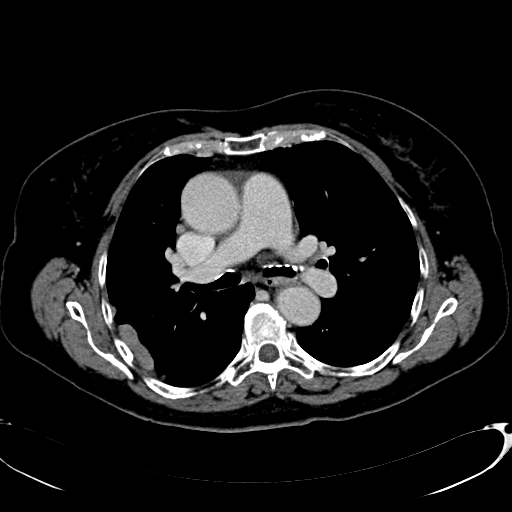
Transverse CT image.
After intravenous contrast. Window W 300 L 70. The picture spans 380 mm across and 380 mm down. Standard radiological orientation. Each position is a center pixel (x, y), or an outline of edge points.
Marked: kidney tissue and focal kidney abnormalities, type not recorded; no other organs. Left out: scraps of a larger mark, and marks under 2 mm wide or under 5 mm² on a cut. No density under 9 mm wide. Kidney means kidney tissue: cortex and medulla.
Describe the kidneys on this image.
This slice is roughly 16 cm above the level of the kidneys and shows no kidney.